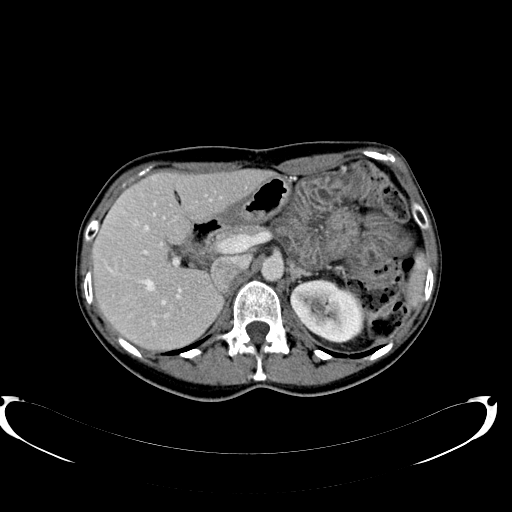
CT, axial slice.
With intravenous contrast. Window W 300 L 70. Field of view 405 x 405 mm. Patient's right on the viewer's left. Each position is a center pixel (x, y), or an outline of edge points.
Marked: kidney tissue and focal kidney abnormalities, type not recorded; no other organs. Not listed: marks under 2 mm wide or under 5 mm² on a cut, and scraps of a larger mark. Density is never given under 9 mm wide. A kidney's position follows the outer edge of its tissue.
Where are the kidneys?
The right kidney is not seen on this cut. Left kidney tissue: outline (318, 280) (327, 280) (329, 281) (329, 283) (334, 285) (339, 290) (352, 295) (357, 304) (361, 308) (362, 324) (358, 333) (349, 338) (349, 340) (343, 342) (330, 341) (329, 338) (323, 337) (312, 331) (302, 322) (291, 305) (291, 294) (299, 285) (309, 282) (315, 282), cut through its upper pole.
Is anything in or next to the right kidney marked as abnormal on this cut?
No.
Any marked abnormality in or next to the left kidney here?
None to list on this cut.